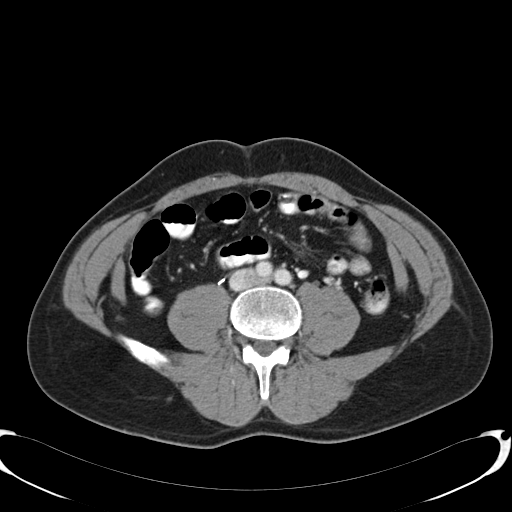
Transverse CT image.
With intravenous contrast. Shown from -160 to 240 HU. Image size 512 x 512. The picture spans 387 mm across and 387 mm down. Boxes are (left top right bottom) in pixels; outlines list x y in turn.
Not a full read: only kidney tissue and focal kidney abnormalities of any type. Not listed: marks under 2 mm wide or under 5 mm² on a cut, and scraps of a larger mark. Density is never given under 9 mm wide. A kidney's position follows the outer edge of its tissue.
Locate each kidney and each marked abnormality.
This slice is roughly 6 cm below the level of the kidney and shows no kidney.